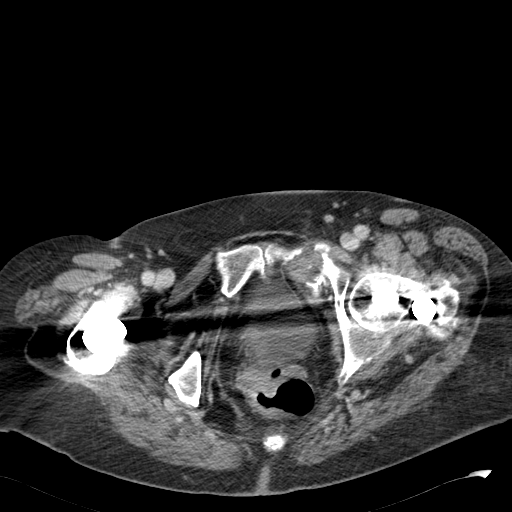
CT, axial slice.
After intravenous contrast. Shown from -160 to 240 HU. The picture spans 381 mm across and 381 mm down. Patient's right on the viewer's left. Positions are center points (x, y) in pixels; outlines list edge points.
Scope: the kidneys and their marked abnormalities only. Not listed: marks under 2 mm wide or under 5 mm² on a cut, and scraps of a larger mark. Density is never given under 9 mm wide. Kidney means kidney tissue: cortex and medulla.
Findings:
No kidney is on this slice, which lies about 15 cm below the level of the kidneys.